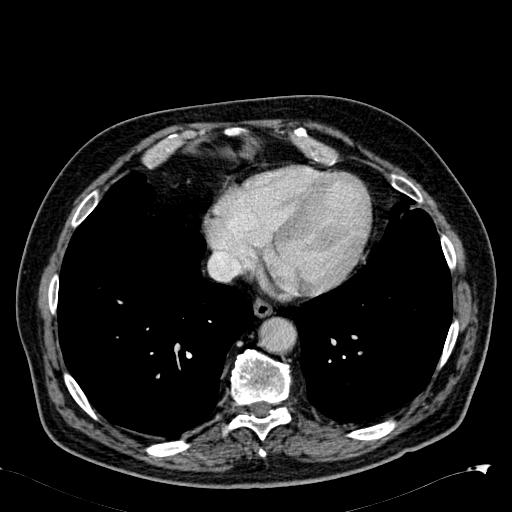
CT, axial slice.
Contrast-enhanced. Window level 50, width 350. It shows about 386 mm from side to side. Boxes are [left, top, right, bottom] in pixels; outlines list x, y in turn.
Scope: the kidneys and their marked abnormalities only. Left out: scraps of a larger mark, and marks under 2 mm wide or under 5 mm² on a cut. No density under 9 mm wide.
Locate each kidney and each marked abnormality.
The slice lies above the level of the kidney, by about 10 cm; no kidney tissue is cut.